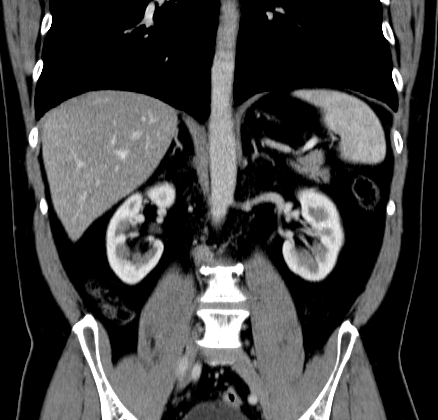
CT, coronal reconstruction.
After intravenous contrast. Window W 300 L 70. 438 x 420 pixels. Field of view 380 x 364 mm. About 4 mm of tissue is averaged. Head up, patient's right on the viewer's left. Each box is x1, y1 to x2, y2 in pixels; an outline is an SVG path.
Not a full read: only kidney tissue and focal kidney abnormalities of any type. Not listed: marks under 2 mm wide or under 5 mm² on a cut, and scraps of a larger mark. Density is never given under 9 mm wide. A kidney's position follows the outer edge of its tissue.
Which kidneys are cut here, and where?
Right kidney tissue: in two parts, outline M135 192L143 193V201L142 206L136 215L137 216L135 222L137 224V229L133 230L131 228L126 236L127 244L130 249L129 253L131 255L135 251L142 257L147 252L150 245L156 241L162 242L164 251L158 263L151 272L140 282L129 285L120 280L113 272L107 256L106 240L108 226L112 216L119 208V206Z and outline M162 183H170L173 185L176 194L173 205L170 207L165 208H160L155 205L148 198L146 194L147 189L150 187Z. The left renal parenchyma is at x1=280 y1=187 x2=346 y2=284.
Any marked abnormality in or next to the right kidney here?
No. No focal abnormality is marked in the right kidney on this image.
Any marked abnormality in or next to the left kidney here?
No. No abnormality is recorded in the left kidney on this cut.